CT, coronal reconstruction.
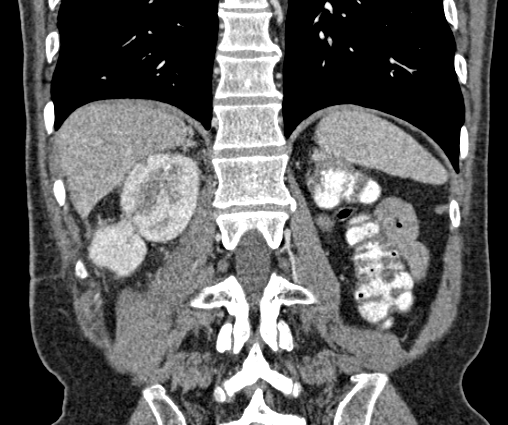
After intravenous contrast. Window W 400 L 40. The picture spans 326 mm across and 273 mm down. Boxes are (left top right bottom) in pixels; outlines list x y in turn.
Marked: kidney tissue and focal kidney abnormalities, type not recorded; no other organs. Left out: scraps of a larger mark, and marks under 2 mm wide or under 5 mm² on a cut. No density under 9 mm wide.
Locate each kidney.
The right renal parenchyma is at (88 151 201 275). No left kidney on this image.
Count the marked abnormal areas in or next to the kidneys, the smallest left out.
One.
Lesion of the right kidney, at (86 232 96 238); seen only at its margin on this cut.